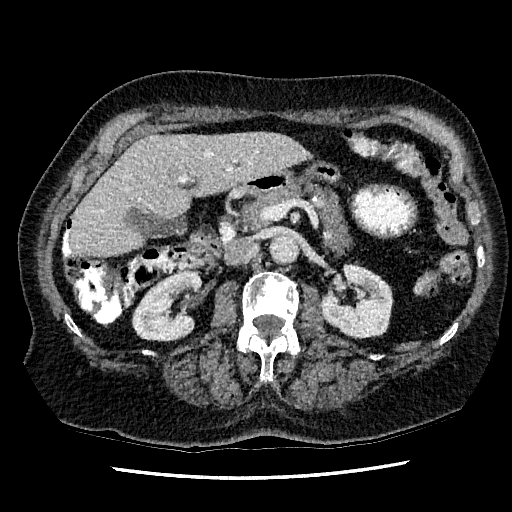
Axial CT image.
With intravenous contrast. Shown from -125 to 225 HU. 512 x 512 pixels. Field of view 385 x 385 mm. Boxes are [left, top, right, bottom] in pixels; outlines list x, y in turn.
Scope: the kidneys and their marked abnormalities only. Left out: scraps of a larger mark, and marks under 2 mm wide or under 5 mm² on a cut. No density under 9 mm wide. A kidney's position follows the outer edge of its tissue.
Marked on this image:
The right renal parenchyma is at [131, 270, 204, 343]. Left kidney tissue: [320, 263, 395, 340]; the slice crosses its interpolar region.
No focal lesion is recorded in either kidney on this cut.